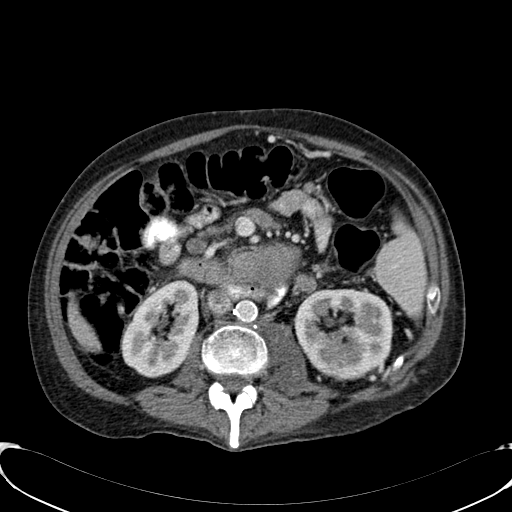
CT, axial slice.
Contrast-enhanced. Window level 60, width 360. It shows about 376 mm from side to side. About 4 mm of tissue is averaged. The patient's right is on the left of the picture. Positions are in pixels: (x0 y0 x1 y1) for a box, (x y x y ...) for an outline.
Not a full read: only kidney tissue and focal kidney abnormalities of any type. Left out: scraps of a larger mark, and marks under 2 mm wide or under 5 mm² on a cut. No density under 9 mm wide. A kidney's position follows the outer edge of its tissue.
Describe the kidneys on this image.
The right renal parenchyma is at (120 279 201 379). The left renal parenchyma is at (293 288 394 379), at the level of its lower pole.
No focal abnormality is marked in either kidney on this image.